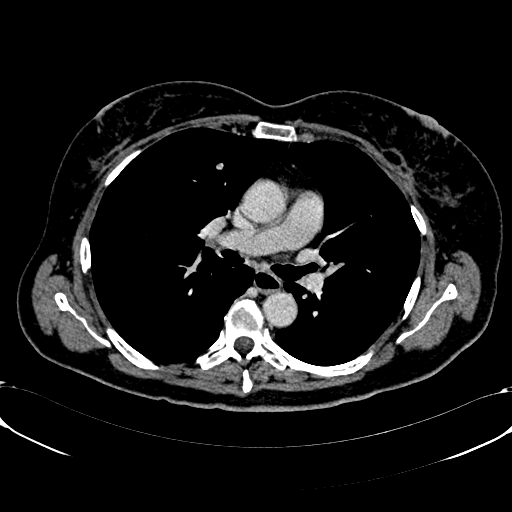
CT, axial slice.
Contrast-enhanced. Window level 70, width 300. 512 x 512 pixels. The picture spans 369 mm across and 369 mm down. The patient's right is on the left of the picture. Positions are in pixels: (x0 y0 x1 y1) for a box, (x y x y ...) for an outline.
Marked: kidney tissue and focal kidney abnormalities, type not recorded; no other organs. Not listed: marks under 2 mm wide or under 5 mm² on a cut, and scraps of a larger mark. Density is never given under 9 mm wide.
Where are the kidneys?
No kidney is on this slice, which lies about 14 cm above the level of the kidneys.
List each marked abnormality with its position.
None.